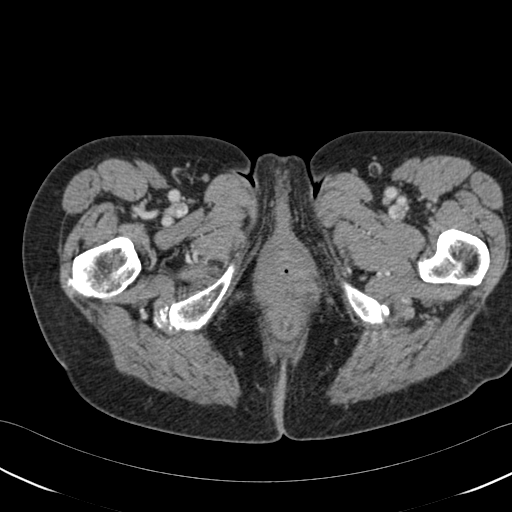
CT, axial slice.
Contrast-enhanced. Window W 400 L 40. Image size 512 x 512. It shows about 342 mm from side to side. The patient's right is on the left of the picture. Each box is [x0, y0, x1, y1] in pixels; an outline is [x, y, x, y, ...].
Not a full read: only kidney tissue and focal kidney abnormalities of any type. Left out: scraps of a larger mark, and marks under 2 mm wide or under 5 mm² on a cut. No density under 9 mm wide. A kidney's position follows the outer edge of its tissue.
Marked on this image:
The slice lies below the level of the kidneys, by about 19 cm; no kidney tissue is cut.